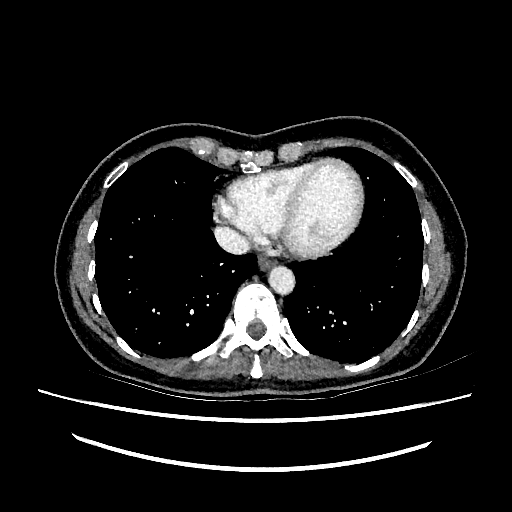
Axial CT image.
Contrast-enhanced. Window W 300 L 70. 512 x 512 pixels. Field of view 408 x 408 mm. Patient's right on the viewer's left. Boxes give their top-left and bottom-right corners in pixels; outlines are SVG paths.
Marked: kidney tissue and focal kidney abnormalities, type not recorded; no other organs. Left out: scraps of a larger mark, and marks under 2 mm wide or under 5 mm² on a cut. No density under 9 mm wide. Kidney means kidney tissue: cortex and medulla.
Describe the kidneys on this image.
No kidney is on this slice, which lies roughly 5 cm above the level of the kidneys.